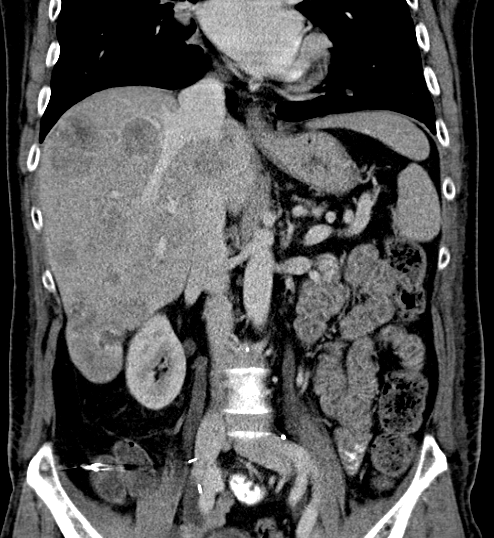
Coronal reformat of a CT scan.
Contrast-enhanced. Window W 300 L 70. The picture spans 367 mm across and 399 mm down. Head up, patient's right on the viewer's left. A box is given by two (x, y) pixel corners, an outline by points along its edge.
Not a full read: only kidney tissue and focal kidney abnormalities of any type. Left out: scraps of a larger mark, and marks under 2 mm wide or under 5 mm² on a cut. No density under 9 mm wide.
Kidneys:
Right kidney (124, 313)-(188, 412). No left kidney on this image.
No focal abnormality is recorded in the right kidney on this cut.